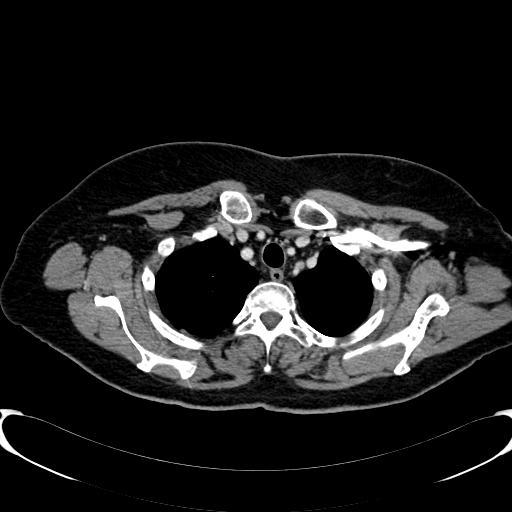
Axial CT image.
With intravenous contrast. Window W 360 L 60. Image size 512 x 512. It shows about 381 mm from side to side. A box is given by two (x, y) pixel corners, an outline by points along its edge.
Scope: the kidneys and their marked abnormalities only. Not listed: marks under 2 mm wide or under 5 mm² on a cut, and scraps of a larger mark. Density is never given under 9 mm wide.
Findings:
The slice lies above the level of the kidneys, by about 26 cm; no kidney tissue is cut.